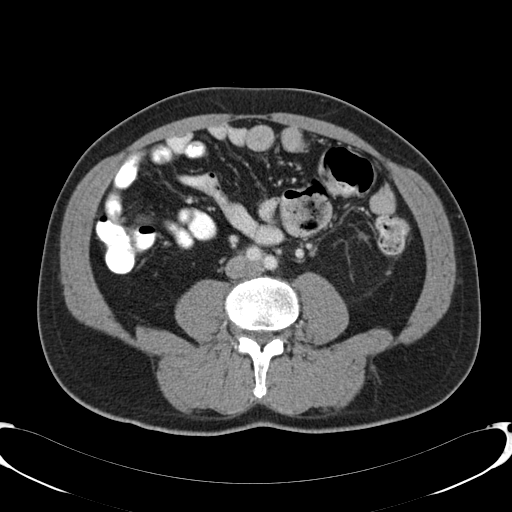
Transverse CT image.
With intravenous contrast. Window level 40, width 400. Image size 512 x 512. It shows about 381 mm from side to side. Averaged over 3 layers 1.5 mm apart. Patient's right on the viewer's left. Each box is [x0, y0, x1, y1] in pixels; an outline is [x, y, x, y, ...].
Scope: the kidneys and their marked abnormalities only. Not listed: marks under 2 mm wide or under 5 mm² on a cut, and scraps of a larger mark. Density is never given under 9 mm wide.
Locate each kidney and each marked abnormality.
No kidney is on this slice, which lies less than 3 cm below the level of the kidneys.